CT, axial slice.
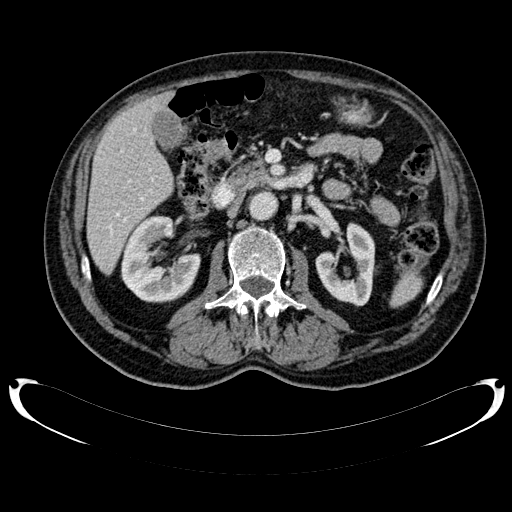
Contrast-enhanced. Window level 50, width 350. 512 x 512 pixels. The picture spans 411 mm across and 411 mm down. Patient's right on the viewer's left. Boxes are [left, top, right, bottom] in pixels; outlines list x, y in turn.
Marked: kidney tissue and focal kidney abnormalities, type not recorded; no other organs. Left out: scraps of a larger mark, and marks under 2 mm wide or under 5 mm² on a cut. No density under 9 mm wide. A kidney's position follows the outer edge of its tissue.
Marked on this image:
The right renal parenchyma is at [120, 214, 203, 304]. The left renal parenchyma is at [314, 221, 377, 308].
No focal abnormality is marked in the left kidney on this image.